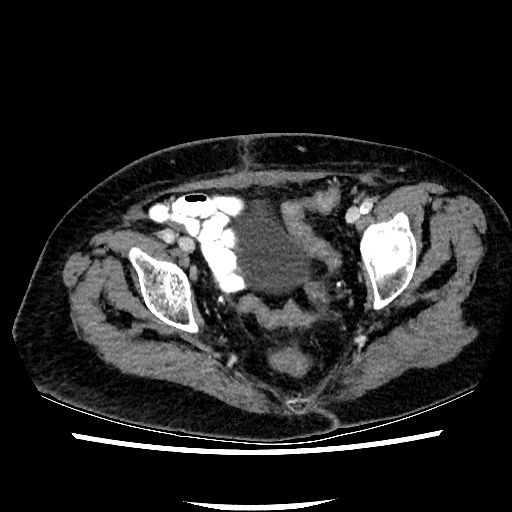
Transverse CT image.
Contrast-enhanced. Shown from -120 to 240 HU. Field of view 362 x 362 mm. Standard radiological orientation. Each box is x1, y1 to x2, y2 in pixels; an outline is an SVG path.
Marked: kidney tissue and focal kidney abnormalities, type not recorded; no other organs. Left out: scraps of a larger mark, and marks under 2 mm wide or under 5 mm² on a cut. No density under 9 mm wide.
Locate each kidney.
No kidney is on this slice, which lies roughly 13 cm below the level of the kidneys.
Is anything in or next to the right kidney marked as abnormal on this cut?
No.
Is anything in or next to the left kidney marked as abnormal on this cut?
No.